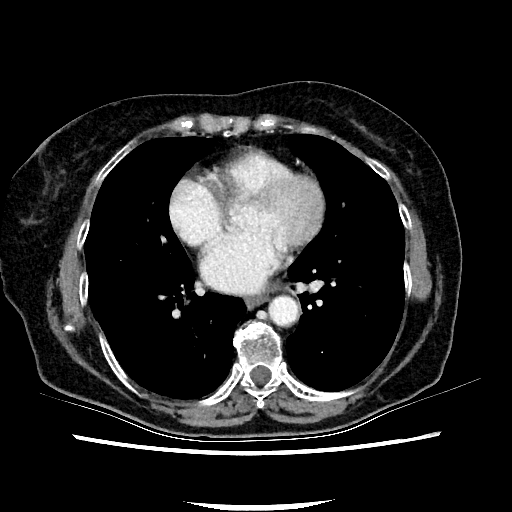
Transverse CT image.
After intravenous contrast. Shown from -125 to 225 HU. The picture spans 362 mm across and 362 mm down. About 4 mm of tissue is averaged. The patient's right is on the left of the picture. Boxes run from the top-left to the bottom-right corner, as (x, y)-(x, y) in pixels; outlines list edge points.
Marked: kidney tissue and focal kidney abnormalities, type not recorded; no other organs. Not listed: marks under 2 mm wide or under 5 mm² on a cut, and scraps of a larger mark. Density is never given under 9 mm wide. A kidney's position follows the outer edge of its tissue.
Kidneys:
No kidney is on this slice, which lies about 11 cm above the level of the kidneys.